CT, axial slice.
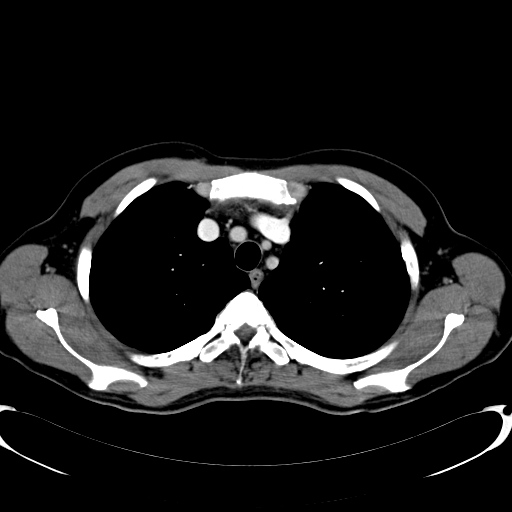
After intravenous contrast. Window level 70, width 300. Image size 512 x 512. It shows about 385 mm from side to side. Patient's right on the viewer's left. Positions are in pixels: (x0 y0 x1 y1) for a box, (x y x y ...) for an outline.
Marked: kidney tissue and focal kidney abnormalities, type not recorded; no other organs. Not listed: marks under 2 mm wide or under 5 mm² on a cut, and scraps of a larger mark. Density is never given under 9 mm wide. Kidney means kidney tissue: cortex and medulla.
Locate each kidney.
No kidney is on this slice, which lies roughly 26 cm above the level of the kidneys.
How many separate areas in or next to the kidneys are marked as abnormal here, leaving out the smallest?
None.